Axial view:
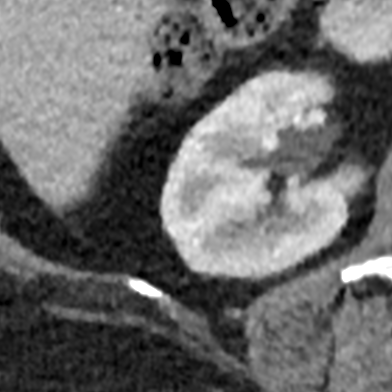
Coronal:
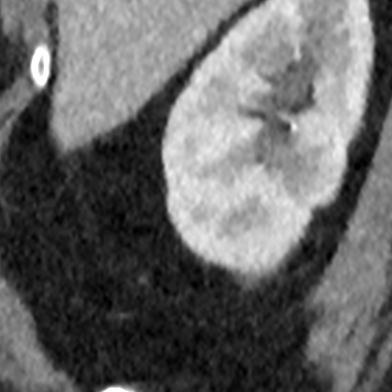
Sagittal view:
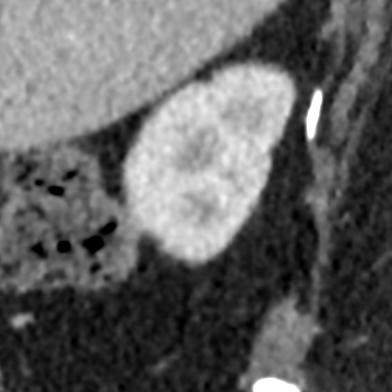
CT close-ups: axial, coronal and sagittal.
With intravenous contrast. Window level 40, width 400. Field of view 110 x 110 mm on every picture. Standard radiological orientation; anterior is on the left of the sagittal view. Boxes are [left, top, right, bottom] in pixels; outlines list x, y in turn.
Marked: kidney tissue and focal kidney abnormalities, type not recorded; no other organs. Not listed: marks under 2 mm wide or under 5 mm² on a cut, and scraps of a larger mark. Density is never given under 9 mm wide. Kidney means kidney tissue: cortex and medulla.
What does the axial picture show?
The right renal parenchyma is at [158, 68, 369, 278], cut through its interpolar region.
No focal abnormality is recorded in the right kidney on this cut.
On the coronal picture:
Right kidney tissue: [160, 0, 376, 281].
No focal abnormality is marked in the right kidney on this image.
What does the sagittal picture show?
Right kidney [119, 60, 300, 268].
No focal abnormality is marked in the right kidney on this image.